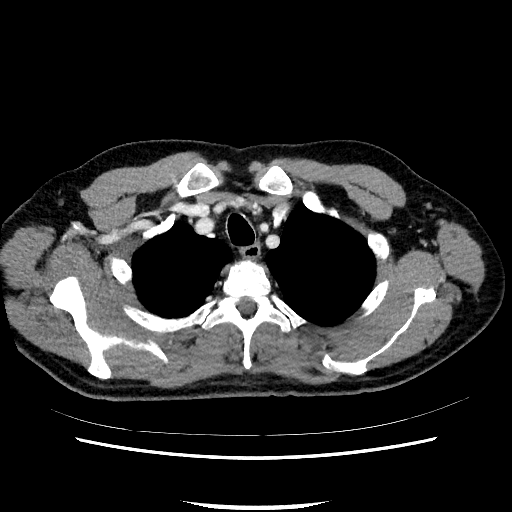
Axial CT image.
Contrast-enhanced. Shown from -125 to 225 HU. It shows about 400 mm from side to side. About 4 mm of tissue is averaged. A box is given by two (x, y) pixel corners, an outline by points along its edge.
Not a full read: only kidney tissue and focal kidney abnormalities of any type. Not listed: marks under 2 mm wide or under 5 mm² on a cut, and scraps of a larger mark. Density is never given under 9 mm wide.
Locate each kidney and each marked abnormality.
This slice is about 24 cm above the level of the kidneys and shows no kidney.